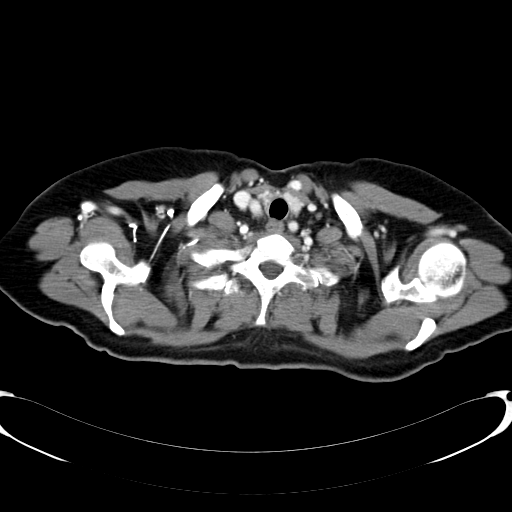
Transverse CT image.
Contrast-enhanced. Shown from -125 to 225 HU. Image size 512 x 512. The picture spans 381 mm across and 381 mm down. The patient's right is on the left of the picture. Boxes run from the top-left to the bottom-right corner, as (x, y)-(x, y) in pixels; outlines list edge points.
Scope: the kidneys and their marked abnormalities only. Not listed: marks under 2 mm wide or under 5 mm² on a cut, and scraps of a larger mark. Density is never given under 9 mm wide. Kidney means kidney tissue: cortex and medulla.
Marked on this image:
This slice is about 21 cm above the level of the kidneys and shows no kidney.